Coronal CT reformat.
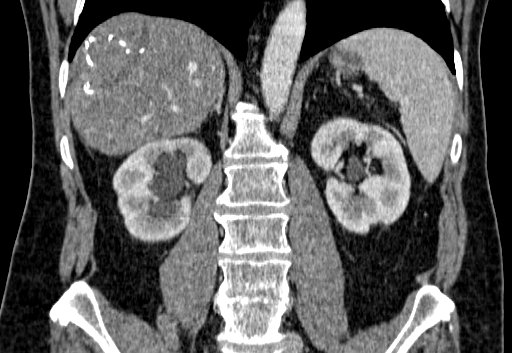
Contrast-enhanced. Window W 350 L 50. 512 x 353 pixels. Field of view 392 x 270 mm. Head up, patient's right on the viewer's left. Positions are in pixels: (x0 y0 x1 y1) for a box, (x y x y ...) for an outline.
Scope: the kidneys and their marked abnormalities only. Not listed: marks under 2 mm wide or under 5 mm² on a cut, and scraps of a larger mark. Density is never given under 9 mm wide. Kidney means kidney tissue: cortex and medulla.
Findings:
The right renal parenchyma is at (112 135 214 245). The left renal parenchyma is at (309 116 412 237).
No focal abnormality is marked in the right kidney on this image.